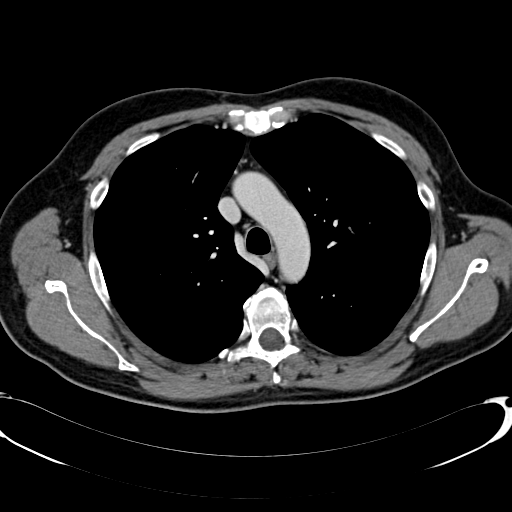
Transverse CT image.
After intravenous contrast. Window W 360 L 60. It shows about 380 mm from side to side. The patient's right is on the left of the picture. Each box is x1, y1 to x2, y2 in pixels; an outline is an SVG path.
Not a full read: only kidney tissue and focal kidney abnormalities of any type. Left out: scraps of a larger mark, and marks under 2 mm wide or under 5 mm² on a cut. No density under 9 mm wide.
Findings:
No kidney is on this slice, which lies about 17 cm above the level of the kidneys.